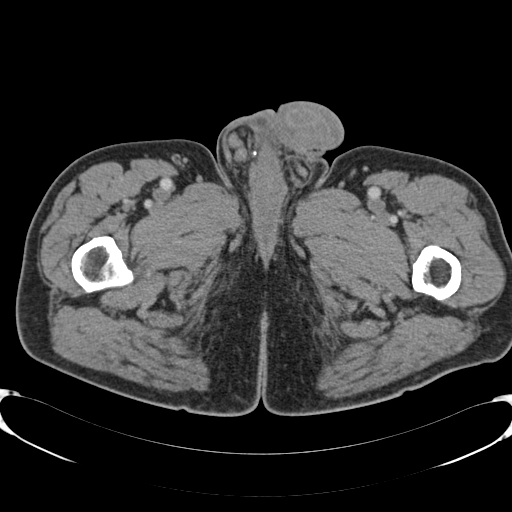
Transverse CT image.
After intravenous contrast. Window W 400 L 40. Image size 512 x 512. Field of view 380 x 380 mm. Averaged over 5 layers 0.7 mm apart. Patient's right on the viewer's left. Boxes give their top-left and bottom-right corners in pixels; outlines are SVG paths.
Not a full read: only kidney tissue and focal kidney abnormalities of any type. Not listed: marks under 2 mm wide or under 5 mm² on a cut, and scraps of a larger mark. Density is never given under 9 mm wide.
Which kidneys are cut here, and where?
No kidney is on this slice, which lies about 25 cm below the level of the kidneys.
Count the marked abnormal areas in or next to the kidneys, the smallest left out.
None.